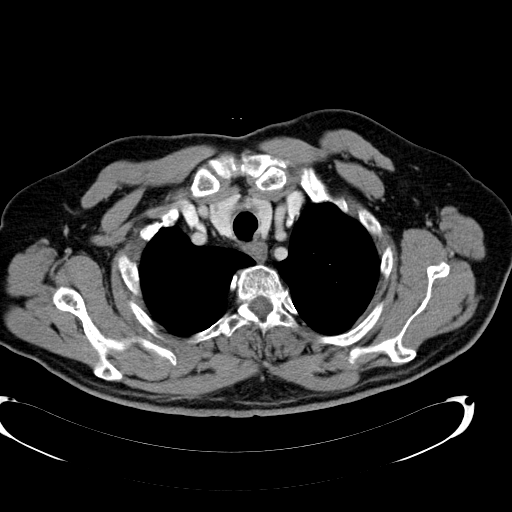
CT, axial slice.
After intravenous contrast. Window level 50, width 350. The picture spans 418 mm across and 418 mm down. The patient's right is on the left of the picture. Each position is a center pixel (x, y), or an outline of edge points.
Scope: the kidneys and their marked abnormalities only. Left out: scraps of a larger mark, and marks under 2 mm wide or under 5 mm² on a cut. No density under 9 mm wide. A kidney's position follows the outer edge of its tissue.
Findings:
This slice is roughly 24 cm above the level of the kidneys and shows no kidney.